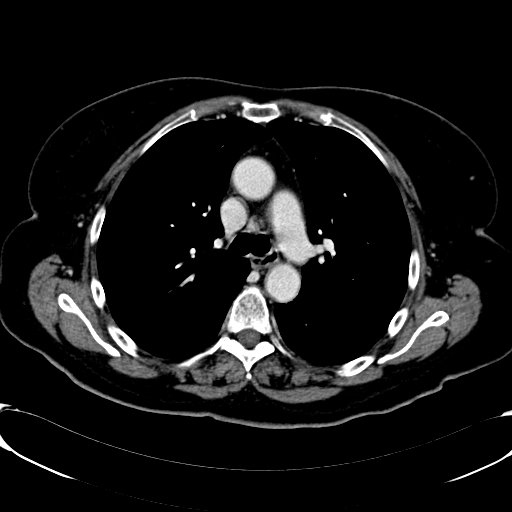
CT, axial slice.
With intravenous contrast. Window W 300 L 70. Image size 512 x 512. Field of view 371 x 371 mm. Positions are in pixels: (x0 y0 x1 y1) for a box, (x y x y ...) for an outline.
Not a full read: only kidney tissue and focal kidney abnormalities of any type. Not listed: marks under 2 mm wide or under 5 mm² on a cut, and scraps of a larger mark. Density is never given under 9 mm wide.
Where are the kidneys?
No kidney is on this slice, which lies roughly 14 cm above the level of the kidneys.
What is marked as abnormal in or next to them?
None.